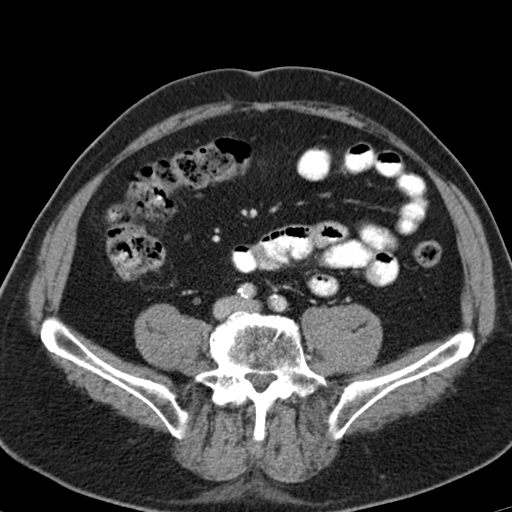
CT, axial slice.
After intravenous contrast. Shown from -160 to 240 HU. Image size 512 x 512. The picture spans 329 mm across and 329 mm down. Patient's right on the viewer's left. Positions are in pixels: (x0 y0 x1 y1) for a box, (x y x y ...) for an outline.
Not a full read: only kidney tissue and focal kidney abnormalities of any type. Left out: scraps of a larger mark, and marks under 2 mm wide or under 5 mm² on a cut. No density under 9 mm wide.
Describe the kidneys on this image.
No kidney is on this slice, which lies about 3 cm below the level of the kidneys.